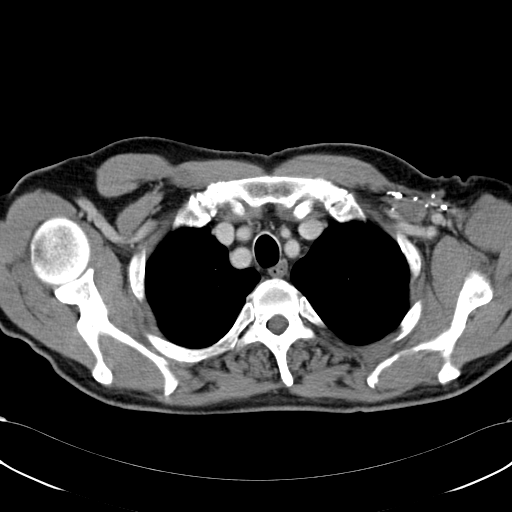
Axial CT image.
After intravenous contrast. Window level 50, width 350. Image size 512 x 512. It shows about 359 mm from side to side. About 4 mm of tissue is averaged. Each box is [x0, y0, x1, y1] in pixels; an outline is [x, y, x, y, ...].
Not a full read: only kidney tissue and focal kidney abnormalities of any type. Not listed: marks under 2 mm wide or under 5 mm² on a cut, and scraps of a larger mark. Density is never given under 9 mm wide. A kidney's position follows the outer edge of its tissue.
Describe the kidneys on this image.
The slice lies above the level of the kidneys, by roughly 25 cm; no kidney tissue is cut.